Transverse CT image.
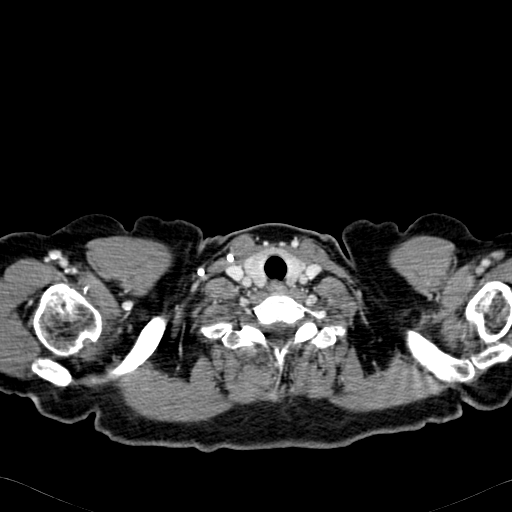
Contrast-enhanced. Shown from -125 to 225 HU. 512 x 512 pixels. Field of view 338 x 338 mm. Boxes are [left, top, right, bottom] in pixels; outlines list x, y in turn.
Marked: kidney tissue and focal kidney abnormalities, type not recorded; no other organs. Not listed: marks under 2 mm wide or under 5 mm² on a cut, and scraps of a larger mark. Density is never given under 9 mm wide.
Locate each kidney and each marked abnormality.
This slice is roughly 24 cm above the level of the kidneys and shows no kidney.